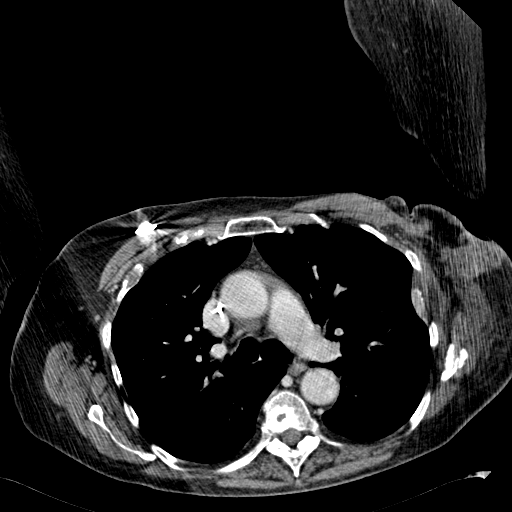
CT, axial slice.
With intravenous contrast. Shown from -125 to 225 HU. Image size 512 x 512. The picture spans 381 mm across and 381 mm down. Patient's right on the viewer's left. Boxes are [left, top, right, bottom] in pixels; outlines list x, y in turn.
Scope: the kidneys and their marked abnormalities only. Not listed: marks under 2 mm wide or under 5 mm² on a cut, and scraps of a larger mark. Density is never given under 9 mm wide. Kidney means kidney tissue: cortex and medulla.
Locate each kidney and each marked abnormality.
The slice lies above the level of the kidneys, by about 13 cm; no kidney tissue is cut.